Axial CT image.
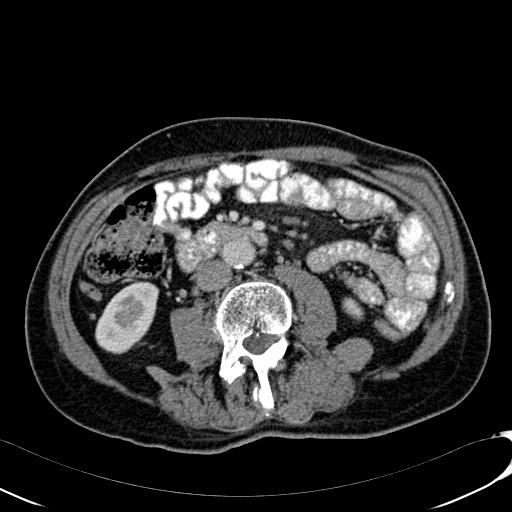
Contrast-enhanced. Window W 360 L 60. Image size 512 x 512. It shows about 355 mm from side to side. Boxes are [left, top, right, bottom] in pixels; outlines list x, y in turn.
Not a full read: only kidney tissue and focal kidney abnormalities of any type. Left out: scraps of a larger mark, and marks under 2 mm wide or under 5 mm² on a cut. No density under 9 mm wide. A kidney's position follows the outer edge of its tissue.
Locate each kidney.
Right kidney tissue: outline [135, 283, 146, 283, 154, 286, 157, 289, 158, 298, 154, 309, 152, 322, 148, 330, 136, 344, 128, 351, 122, 354, 116, 354, 107, 350, 98, 341, 97, 325, 101, 321, 105, 313, 105, 307, 114, 299, 115, 294, 121, 289, 126, 288, 131, 284], cut through its lower pole. Left kidney tissue: outline [345, 299, 351, 299, 358, 304, 358, 306, 362, 310, 363, 314, 361, 319, 354, 318, 346, 312, 344, 309], cut through its lower pole.
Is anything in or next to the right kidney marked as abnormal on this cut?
No. No focal abnormality is recorded in the right kidney on this cut.
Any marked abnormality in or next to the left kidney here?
No. No focal abnormality is marked in the left kidney on this image.